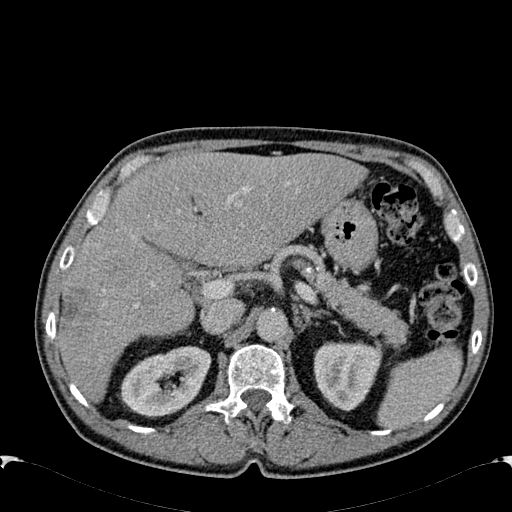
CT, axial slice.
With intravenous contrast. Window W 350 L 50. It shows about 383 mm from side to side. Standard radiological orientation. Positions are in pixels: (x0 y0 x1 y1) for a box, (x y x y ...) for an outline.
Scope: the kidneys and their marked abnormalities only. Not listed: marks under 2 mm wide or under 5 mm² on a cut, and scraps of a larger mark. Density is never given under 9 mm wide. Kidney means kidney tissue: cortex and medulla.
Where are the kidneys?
The right renal parenchyma is at (120 345 213 418). The left renal parenchyma is at (313 341 384 412); the slice crosses its upper third.
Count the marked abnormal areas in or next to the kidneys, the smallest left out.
None.
No focal abnormality is marked in either kidney on this image.